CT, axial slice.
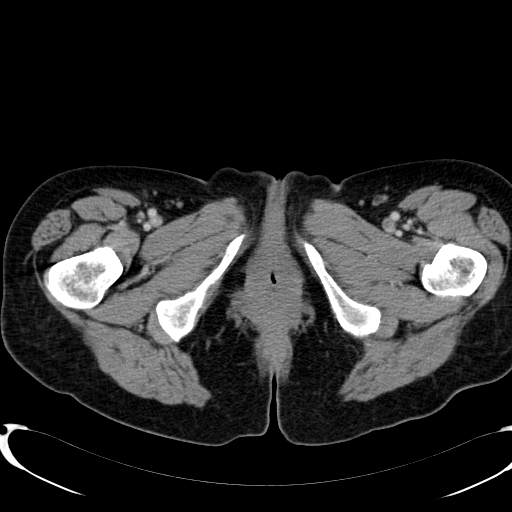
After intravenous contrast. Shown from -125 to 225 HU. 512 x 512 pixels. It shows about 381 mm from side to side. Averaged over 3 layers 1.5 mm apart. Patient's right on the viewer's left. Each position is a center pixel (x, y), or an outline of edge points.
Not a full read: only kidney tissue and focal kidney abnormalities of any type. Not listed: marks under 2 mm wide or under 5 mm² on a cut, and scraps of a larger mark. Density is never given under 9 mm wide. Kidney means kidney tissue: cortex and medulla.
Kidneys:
This slice is roughly 21 cm below the level of the kidneys and shows no kidney.